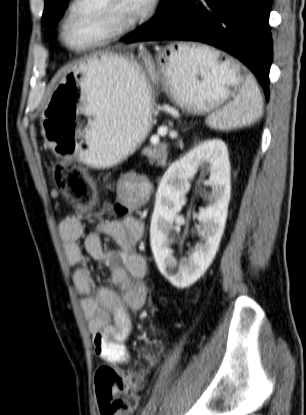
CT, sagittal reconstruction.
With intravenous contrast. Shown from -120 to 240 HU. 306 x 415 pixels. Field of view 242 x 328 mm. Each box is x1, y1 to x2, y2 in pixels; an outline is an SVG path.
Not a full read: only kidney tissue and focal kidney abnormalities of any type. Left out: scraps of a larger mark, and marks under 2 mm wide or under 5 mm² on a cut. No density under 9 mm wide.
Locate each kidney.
Left kidney tissue: x1=148 y1=136 x2=233 y2=291.
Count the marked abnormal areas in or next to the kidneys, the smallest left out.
One.
- Abnormality of the left kidney, anterior lower pole, 11 x 9 mm, at x1=165 y1=264 x2=181 y2=277.